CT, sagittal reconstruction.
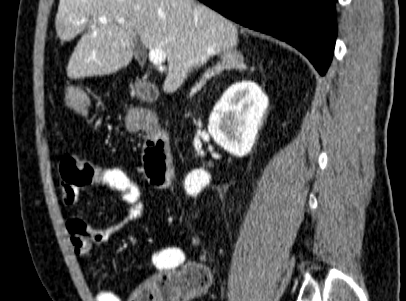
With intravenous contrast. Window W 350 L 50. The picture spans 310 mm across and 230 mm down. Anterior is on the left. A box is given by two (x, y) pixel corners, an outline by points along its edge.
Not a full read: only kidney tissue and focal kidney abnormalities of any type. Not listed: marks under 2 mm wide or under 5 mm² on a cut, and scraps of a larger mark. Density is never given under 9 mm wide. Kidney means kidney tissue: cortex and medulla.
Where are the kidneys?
Right kidney tissue: in two parts, outline (195, 169) (205, 169) (209, 175) (209, 181) (208, 184) (200, 192) (194, 196) (187, 192) (186, 179) (188, 175) and outline (239, 81) (254, 81) (267, 96) (267, 110) (263, 115) (262, 121) (256, 133) (254, 145) (245, 157) (234, 157) (228, 153) (220, 145) (215, 143) (212, 135) (208, 130) (210, 114) (213, 111) (214, 107) (220, 101) (228, 88).
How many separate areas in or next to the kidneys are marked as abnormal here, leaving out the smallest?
None to list on this cut.